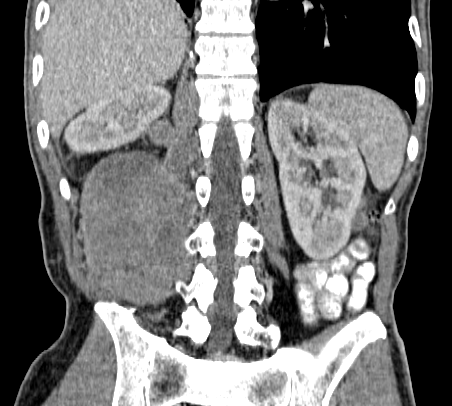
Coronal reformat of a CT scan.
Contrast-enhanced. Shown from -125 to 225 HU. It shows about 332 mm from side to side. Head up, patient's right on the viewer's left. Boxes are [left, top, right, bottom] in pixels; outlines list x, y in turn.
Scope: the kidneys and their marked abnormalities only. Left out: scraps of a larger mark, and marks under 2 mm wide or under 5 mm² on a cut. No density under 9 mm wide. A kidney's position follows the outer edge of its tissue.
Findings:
Right kidney tissue: [61, 82, 173, 155]. Left kidney [266, 96, 369, 261].
No focal abnormality is marked in either kidney on this image.